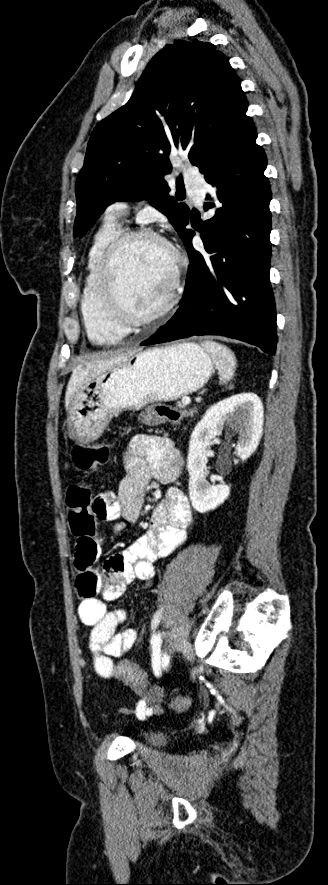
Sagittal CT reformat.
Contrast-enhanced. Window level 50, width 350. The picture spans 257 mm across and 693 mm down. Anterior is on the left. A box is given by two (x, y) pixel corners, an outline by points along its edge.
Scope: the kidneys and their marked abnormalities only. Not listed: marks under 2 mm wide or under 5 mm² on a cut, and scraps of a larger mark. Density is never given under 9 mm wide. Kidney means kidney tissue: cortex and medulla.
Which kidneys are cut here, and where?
The left renal parenchyma is at (185, 390)-(265, 513).
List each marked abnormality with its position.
The left kidney shows no marked focal abnormality here.